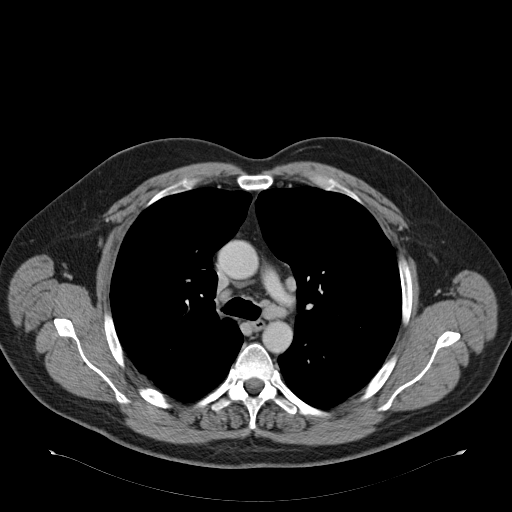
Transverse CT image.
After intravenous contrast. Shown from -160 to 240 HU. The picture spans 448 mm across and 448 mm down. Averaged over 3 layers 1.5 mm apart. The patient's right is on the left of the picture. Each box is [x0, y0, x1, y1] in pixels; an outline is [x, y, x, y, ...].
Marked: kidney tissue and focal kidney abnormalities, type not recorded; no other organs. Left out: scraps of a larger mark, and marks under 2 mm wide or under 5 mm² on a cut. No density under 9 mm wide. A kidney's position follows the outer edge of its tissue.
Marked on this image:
No kidney is on this slice, which lies about 19 cm above the level of the kidneys.